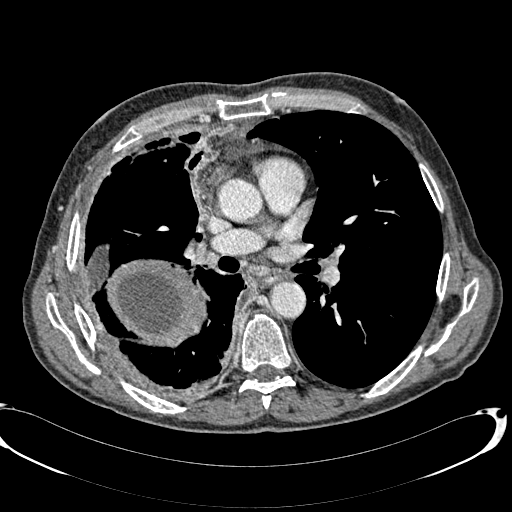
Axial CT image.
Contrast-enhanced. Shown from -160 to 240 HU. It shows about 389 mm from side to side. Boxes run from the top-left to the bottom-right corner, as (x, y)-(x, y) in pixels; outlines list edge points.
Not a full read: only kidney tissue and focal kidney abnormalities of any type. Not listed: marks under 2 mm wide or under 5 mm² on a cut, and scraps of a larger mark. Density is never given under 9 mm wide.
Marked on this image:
This slice is about 14 cm above the level of the kidney and shows no kidney.